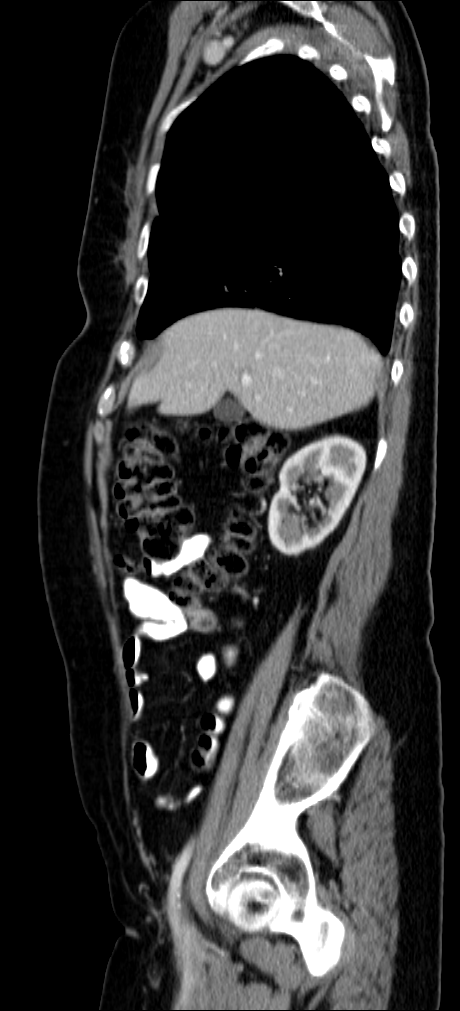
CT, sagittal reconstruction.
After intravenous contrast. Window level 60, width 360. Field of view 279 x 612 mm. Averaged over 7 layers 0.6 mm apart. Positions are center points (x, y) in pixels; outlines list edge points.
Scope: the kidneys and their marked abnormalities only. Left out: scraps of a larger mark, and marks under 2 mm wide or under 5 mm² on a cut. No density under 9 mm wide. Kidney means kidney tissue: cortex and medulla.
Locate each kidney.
Right kidney tissue: outline (334, 435) (348, 437) (364, 449) (366, 453) (366, 466) (362, 479) (353, 500) (339, 520) (333, 532) (328, 533) (326, 537) (319, 543) (299, 555) (289, 556) (282, 552) (271, 542) (268, 531) (269, 511) (273, 498) (279, 491) (280, 471) (288, 459) (300, 449) (308, 444) (316, 443) (318, 441).
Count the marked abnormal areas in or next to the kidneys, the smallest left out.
None.
No focal abnormality is marked in the right kidney on this image.